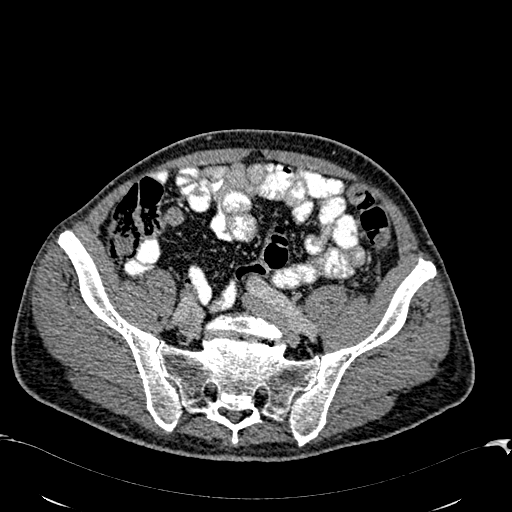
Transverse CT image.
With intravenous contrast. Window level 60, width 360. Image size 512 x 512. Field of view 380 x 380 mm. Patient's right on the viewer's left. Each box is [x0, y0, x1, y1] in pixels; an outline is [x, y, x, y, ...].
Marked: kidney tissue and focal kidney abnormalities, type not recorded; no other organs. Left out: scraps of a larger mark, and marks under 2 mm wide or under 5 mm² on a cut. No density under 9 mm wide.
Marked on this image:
The slice lies below the level of the kidneys, by less than 3 cm; no kidney tissue is cut.